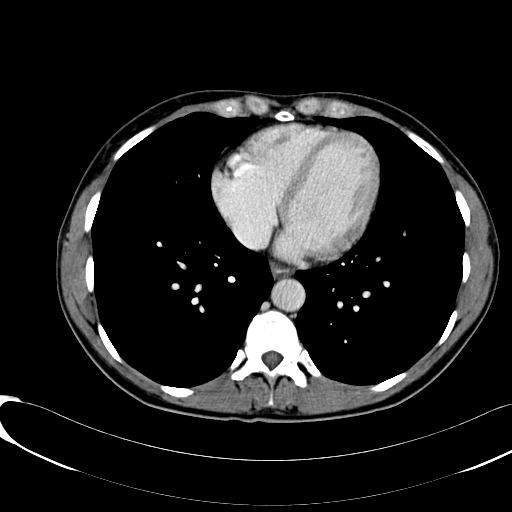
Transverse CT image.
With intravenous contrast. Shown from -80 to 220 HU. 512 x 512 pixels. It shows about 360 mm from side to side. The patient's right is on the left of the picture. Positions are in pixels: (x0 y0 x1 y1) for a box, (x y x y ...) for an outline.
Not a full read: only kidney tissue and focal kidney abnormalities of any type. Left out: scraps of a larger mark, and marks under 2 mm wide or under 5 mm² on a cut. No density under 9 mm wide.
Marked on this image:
No kidney is on this slice, which lies about 6 cm above the level of the kidneys.